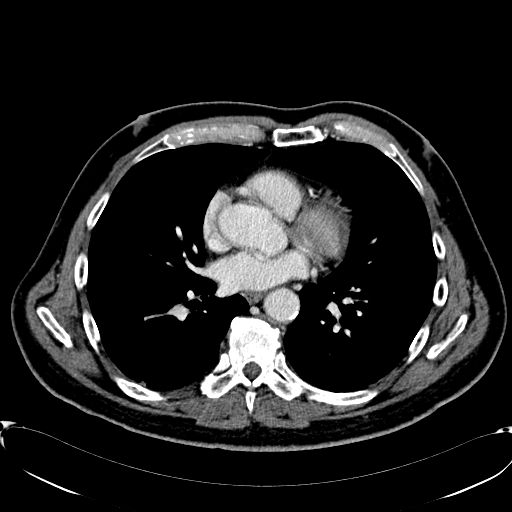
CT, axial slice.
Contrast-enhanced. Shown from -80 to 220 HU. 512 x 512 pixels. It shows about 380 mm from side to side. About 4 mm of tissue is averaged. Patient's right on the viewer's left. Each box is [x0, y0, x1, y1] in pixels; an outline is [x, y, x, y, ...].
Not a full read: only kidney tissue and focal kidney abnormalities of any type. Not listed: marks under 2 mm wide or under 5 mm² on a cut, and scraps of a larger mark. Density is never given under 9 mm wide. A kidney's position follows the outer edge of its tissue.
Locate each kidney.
No kidney is on this slice, which lies about 11 cm above the level of the kidney.
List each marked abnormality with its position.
None.